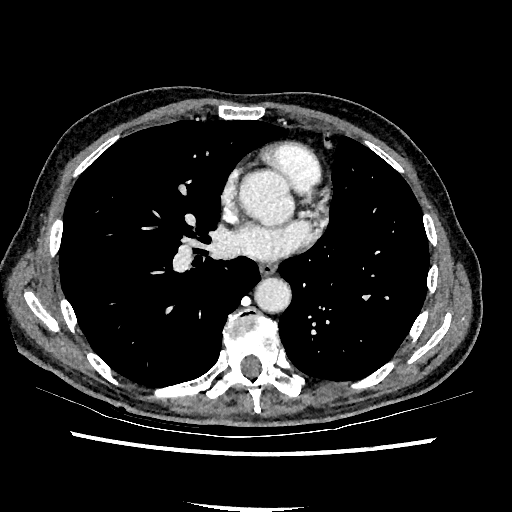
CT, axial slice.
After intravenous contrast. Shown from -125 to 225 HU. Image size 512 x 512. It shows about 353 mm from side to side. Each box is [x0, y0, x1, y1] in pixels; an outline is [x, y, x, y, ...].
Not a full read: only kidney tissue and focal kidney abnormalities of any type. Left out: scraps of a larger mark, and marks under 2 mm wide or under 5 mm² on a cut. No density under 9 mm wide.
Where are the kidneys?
No kidney is on this slice, which lies about 10 cm above the level of the kidneys.
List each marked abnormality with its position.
None.